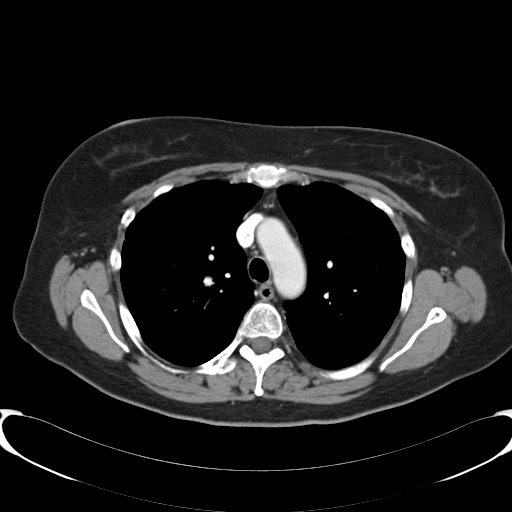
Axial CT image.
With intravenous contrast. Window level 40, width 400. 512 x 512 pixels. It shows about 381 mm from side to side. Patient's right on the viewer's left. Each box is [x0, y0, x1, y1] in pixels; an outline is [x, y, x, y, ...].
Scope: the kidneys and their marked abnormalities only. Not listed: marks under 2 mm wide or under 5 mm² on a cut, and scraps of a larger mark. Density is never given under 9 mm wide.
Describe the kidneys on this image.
No kidney is on this slice, which lies roughly 20 cm above the level of the kidneys.